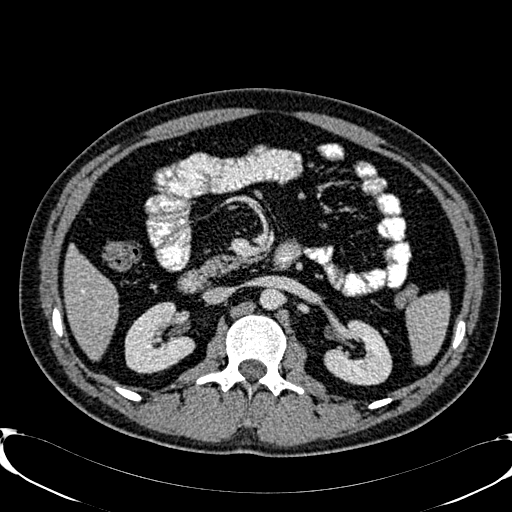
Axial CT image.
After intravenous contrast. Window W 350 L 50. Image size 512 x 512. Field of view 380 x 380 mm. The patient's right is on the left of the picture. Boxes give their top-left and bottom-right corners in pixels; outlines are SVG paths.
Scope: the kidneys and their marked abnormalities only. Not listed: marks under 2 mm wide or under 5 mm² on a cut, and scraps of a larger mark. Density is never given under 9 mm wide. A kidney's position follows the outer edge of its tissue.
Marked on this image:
Right kidney tissue: x1=123 y1=301 x2=194 y2=375, at the level of its interpolar region. Left kidney tissue: x1=322 y1=319 x2=394 y2=386, cut through its interpolar region.
No focal abnormality is marked in either kidney on this image.